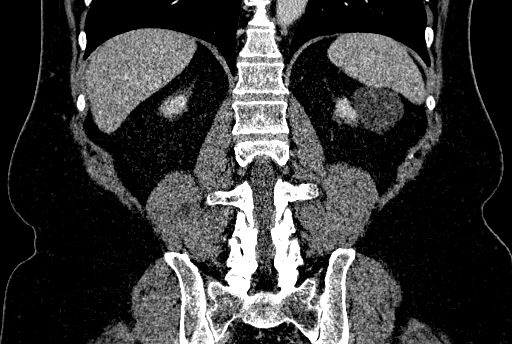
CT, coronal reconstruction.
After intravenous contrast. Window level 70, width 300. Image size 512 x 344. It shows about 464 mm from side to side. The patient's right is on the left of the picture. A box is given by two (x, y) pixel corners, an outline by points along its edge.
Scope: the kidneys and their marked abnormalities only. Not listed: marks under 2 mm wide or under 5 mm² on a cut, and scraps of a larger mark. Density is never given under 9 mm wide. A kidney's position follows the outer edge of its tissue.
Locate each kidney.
Right kidney tissue: outline (180, 95) (184, 95) (188, 97) (185, 108) (185, 112) (182, 117) (175, 117) (173, 119) (173, 121) (169, 121) (169, 119) (167, 117) (164, 117) (163, 115) (161, 115) (160, 108) (171, 97). Left kidney tissue: outline (342, 99) (347, 99) (349, 104) (356, 111) (357, 113) (356, 124) (347, 124) (346, 123) (348, 120) (347, 119) (341, 119) (341, 117) (339, 115) (334, 114) (337, 108) (337, 103).
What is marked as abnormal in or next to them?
- The left kidney has a lesion of 4.8 x 4.3 cm, lateral part, outline (365, 86) (376, 88) (380, 88) (382, 86) (390, 87) (398, 92) (398, 96) (403, 105) (402, 117) (395, 123) (392, 128) (385, 131) (383, 134) (377, 134) (364, 127) (363, 123) (358, 119) (358, 115) (354, 110) (354, 93) (360, 87); attenuation near 0 HU, darker than the nearby kidney tissue (about 105 HU).
No focal abnormality is marked in the right kidney on this image.